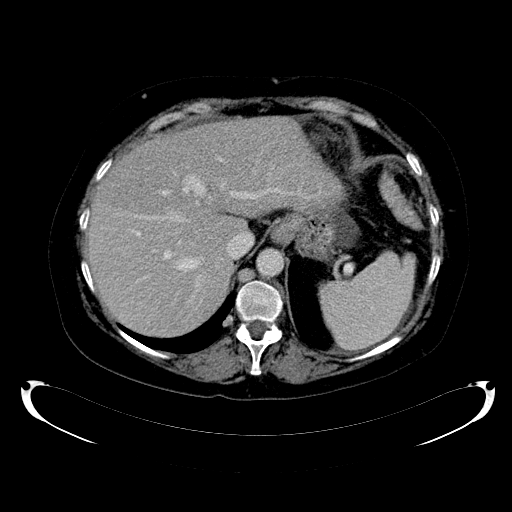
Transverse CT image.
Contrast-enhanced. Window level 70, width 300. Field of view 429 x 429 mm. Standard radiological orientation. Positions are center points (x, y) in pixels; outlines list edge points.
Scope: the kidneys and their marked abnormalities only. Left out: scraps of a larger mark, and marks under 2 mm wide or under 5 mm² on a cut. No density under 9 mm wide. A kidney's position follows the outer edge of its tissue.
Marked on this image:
This slice is roughly 3 cm above the level of the kidney and shows no kidney.